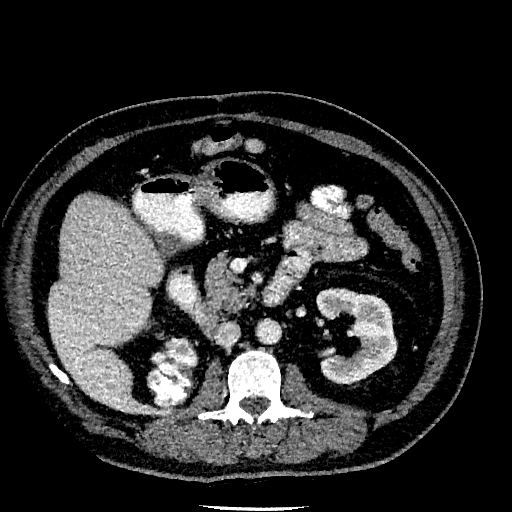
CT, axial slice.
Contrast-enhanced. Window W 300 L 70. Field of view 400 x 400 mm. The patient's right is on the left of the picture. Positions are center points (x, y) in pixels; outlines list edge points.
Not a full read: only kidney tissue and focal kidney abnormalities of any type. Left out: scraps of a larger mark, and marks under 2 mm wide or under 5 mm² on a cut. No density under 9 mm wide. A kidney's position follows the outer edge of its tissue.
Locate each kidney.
The right kidney is absent. Left kidney tissue: outline (329, 289) (344, 289) (359, 295) (371, 295) (383, 301) (388, 306) (389, 309) (393, 334) (397, 347) (395, 350) (395, 354) (389, 363) (359, 381) (342, 383) (329, 380) (323, 374) (320, 368) (321, 362) (332, 356) (350, 359) (359, 354) (363, 347) (363, 343) (355, 332) (356, 321) (351, 316) (342, 312) (339, 312) (335, 317) (329, 317) (322, 313) (318, 305) (318, 297) (321, 293), cut through its interpolar region.
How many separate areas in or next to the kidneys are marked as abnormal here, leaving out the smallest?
None.
The left kidney shows no marked focal lesion here.